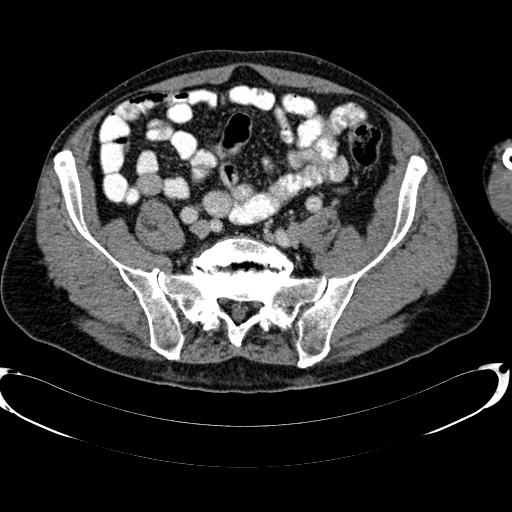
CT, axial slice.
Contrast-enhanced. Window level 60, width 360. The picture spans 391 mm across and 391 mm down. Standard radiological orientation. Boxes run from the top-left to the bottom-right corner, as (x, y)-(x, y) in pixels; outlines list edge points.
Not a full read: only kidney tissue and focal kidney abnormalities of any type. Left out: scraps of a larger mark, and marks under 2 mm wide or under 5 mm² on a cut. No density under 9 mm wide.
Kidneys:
This slice is about 7 cm below the level of the kidneys and shows no kidney.